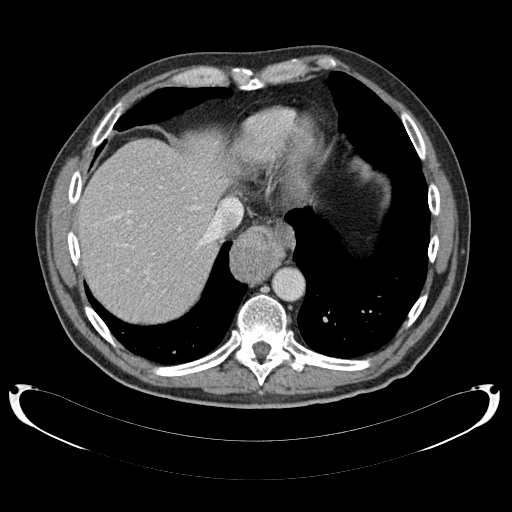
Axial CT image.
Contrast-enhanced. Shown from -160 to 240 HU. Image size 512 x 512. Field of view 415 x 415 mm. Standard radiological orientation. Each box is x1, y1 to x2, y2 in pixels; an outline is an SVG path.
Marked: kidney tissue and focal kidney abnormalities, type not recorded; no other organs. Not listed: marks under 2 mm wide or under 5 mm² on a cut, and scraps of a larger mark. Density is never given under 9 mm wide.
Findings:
The slice lies above the level of the kidneys, by about 6 cm; no kidney tissue is cut.